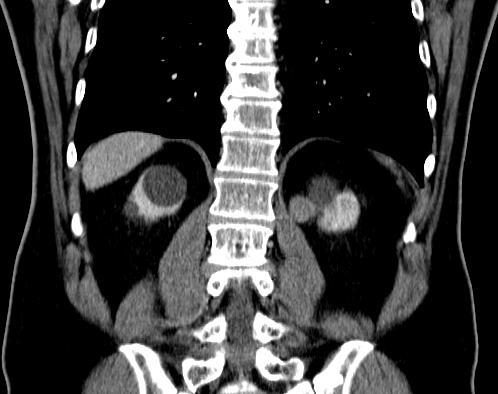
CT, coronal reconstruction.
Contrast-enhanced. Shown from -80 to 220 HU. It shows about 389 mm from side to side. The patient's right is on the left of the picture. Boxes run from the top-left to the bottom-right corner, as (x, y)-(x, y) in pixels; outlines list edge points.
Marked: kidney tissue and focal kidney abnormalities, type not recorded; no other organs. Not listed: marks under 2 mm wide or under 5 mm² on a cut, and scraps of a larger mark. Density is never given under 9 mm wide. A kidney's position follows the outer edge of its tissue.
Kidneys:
Right kidney tissue: outline (140, 178) (142, 178) (142, 186) (143, 189) (145, 190) (145, 195) (150, 200) (151, 203) (160, 207) (172, 207) (183, 201) (178, 211) (169, 215) (164, 215) (159, 219) (156, 219) (153, 221) (146, 221) (142, 217) (137, 219) (139, 214) (139, 208) (137, 203) (133, 201) (132, 196) (134, 189). Left kidney tissue: outline (342, 190) (347, 191) (358, 200) (358, 222) (354, 228) (344, 232) (328, 232) (321, 228) (321, 226) (318, 224) (317, 219) (313, 215) (314, 212) (333, 207) (337, 202) (337, 194).
[{"finding": "abnormality", "kidney": "right", "site": "lateral part", "size": "14 mm", "density": "about 20 HU inside, close to water in density", "location": "(122, 199)-(140, 219)"},
{"finding": "abnormality", "kidney": "right", "site": "medial part", "size": "38 mm", "density": "average density 5 HU, close to water in density, darker than the nearby kidney tissue (about 125 HU)", "location": "outline (157, 165) (169, 165) (175, 167) (182, 173) (187, 183) (185, 197) (180, 203) (173, 207) (156, 206) (150, 203) (150, 201) (145, 196) (145, 192) (142, 187) (142, 174) (143, 172) (148, 171) (150, 167)"},
{"finding": "abnormality", "kidney": "left", "site": "medial part", "size": "45 mm", "density": "mean about 30 HU, hypodense to the adjacent parenchyma (100 HU)", "location": "outline (316, 177) (327, 177) (335, 181) (338, 188) (337, 203) (333, 208) (315, 211) (311, 215) (309, 221) (305, 223) (296, 223) (293, 221) (292, 214) (290, 212) (291, 199) (297, 196) (304, 196) (310, 200) (312, 197) (310, 181)"}]